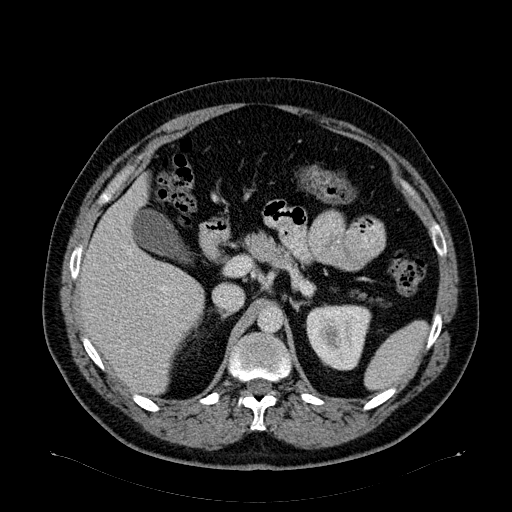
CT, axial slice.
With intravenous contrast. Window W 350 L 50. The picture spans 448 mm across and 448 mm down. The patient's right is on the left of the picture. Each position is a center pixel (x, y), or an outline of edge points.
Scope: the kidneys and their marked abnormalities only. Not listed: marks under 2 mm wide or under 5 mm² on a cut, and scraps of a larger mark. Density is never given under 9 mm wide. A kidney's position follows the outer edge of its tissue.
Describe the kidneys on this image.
The right kidney is barely touched by this cut. Left kidney tissue: outline (327, 306) (358, 306) (367, 310) (369, 314) (369, 323) (360, 357) (357, 365) (352, 369) (340, 370) (330, 366) (319, 357) (311, 345) (309, 336) (307, 334) (307, 319) (310, 314) (317, 308), cut through its upper pole.
No lesion is recorded in the left kidney on this cut.